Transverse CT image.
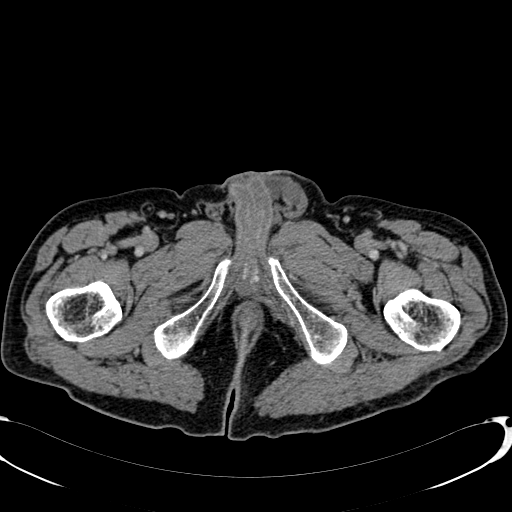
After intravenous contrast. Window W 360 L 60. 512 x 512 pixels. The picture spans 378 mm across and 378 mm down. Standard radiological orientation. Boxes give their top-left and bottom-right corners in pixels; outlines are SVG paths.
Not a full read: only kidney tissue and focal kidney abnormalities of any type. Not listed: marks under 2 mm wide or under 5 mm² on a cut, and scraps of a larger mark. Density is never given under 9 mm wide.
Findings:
No kidney is on this slice, which lies roughly 20 cm below the level of the kidneys.